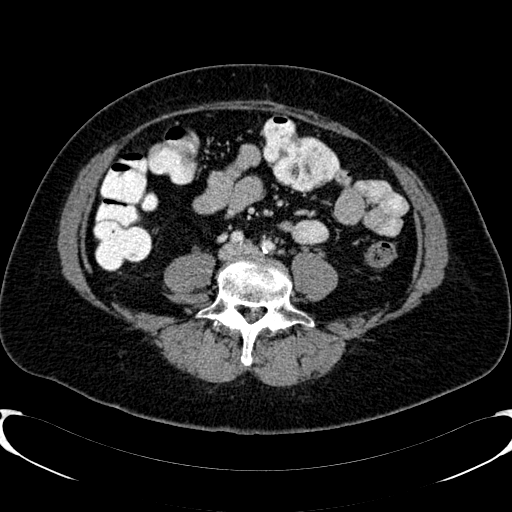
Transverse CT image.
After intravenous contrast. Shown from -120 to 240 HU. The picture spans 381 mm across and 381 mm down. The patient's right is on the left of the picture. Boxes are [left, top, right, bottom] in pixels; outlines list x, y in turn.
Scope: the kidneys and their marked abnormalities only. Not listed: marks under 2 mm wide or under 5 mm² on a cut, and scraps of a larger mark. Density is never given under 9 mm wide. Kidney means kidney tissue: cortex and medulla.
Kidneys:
No kidney is on this slice, which lies less than 3 cm below the level of the kidneys.